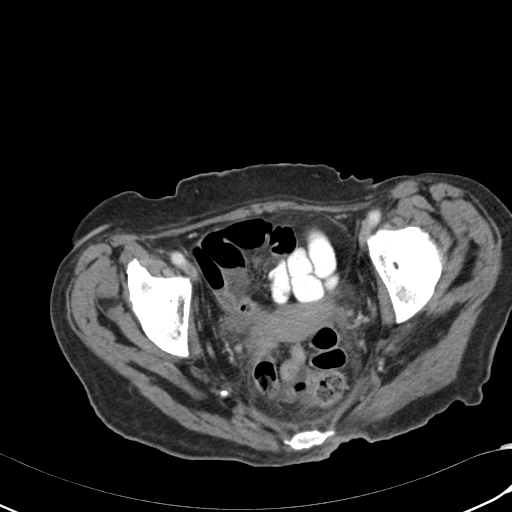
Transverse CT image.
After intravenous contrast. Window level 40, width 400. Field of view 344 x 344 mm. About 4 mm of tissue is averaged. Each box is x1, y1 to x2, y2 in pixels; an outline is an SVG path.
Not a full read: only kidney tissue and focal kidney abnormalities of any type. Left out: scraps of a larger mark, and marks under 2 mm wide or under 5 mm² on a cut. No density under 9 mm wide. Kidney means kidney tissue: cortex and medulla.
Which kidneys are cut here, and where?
No kidney is on this slice, which lies roughly 14 cm below the level of the kidneys.
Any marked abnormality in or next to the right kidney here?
No.
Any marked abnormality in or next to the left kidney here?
No.